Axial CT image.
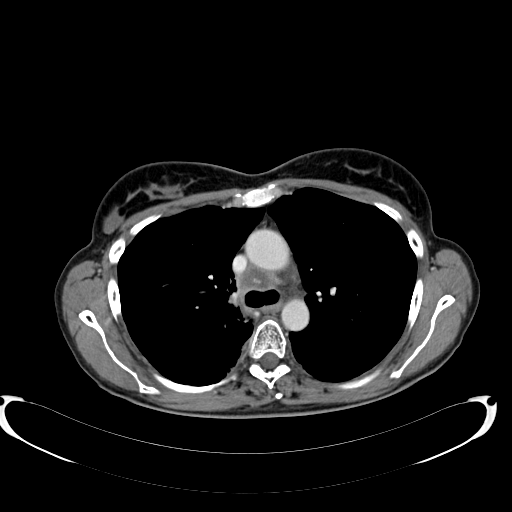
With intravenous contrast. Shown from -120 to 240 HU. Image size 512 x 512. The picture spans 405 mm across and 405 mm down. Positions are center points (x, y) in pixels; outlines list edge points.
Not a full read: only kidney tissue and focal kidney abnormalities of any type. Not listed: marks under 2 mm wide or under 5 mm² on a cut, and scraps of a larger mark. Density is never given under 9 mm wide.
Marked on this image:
The slice lies above the level of the kidney, by roughly 18 cm; no kidney tissue is cut.